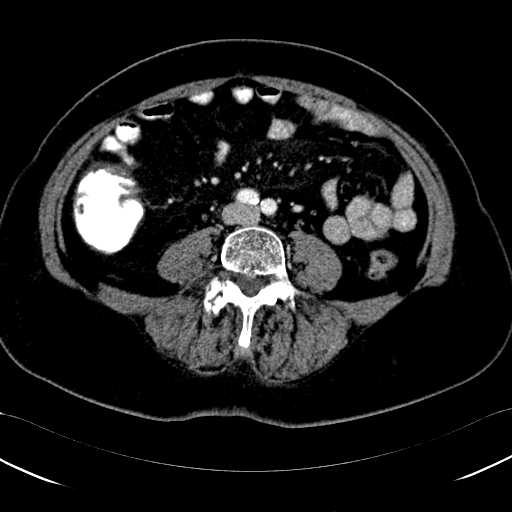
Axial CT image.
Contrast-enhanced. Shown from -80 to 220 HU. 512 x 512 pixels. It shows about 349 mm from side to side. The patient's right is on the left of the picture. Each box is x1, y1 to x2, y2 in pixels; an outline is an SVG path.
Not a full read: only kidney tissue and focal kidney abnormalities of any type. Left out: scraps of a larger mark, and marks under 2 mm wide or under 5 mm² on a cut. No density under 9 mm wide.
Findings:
The slice lies below the level of the kidneys, by less than 3 cm; no kidney tissue is cut.